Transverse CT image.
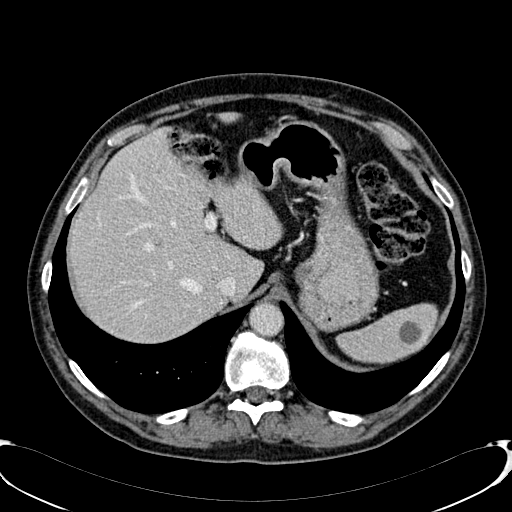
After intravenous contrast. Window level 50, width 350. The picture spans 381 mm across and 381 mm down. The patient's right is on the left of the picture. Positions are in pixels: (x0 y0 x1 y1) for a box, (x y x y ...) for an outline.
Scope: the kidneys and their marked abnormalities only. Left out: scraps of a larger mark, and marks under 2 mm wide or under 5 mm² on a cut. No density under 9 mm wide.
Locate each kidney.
No kidney is on this slice, which lies roughly 4 cm above the level of the kidneys.
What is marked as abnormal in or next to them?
None.